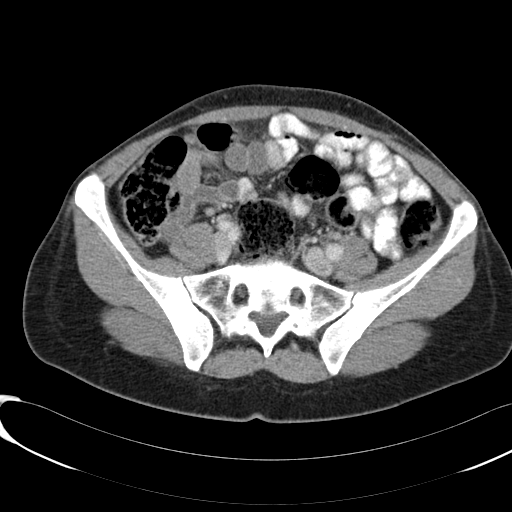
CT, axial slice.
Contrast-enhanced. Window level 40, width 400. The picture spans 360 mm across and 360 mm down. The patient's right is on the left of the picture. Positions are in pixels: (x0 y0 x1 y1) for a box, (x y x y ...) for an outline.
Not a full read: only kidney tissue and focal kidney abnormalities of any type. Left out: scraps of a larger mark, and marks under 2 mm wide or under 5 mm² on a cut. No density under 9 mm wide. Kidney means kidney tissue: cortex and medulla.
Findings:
No kidney is on this slice, which lies about 6 cm below the level of the kidneys.